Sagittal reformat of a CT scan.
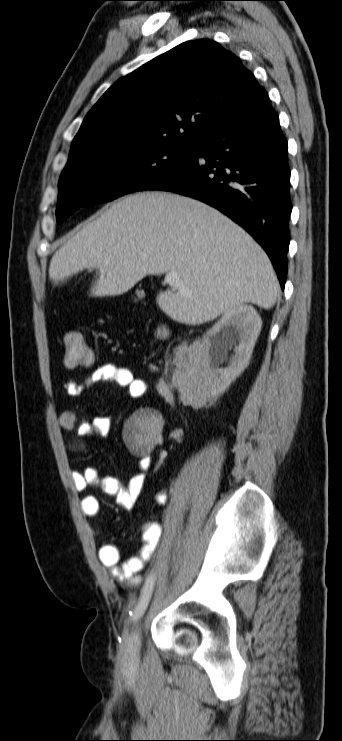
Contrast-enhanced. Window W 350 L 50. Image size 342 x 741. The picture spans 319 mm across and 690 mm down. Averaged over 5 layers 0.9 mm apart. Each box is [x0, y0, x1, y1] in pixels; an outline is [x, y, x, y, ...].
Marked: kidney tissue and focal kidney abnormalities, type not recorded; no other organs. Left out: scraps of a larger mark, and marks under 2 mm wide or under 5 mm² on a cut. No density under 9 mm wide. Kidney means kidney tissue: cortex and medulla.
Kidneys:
Right kidney tissue: in two parts, [188, 341, 211, 351] and outline [239, 305, 251, 306, 262, 320, 262, 327, 251, 351, 249, 362, 243, 372, 223, 392, 216, 401, 210, 403, 209, 401, 215, 397, 219, 390, 219, 382, 213, 376, 210, 367, 218, 371, 225, 369, 228, 366, 231, 357, 239, 343, 240, 338, 236, 327, 225, 327, 223, 330, 216, 330, 214, 333, 209, 335, 206, 340, 203, 339, 207, 334, 207, 332, 212, 331, 211, 328, 229, 309].
Lesion of the right kidney, anterior part, 61 x 47 mm, outline [178, 345, 189, 345, 191, 346, 191, 349, 198, 349, 207, 345, 208, 355, 211, 364, 210, 368, 216, 379, 219, 381, 219, 391, 215, 398, 209, 402, 209, 404, 198, 406, 196, 408, 181, 404, 181, 401, 183, 400, 181, 398, 184, 396, 184, 392, 180, 390, 176, 385, 174, 386, 170, 383, 173, 379, 173, 372, 175, 371, 171, 366, 174, 364, 173, 351]; attenuation near 65 HU, similar to the adjacent parenchyma (60 HU).